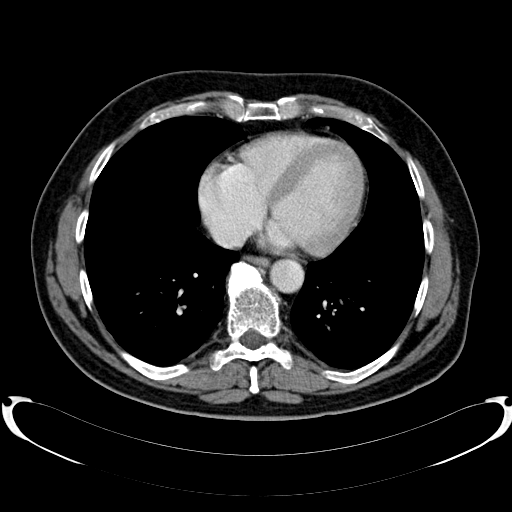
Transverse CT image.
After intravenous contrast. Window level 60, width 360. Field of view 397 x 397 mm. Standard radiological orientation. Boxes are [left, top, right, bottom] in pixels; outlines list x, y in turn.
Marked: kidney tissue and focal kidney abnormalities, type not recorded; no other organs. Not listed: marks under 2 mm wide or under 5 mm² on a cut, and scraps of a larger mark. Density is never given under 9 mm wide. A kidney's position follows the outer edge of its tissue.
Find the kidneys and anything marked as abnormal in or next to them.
No kidney is on this slice, which lies about 10 cm above the level of the kidneys.